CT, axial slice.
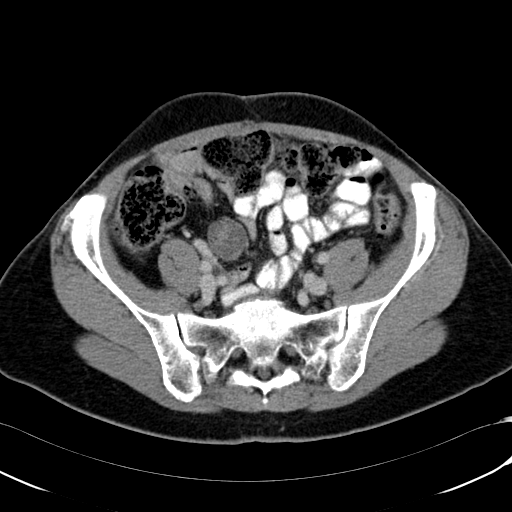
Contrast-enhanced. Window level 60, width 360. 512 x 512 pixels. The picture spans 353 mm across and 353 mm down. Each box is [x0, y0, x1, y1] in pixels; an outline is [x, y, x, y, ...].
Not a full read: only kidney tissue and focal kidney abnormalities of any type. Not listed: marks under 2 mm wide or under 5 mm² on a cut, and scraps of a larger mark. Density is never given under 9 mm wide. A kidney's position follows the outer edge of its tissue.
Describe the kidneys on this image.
No kidney is on this slice, which lies roughly 7 cm below the level of the kidneys.